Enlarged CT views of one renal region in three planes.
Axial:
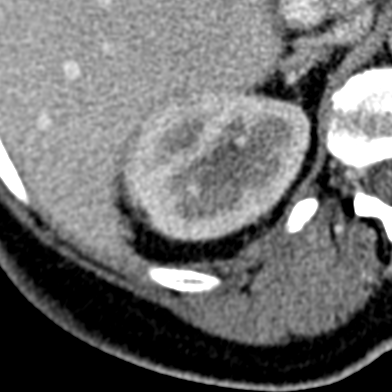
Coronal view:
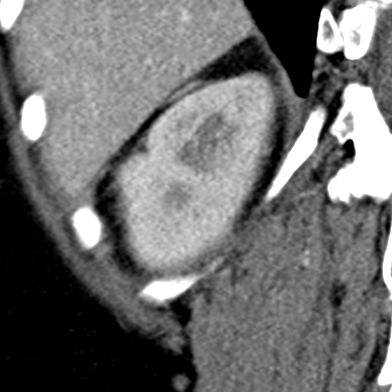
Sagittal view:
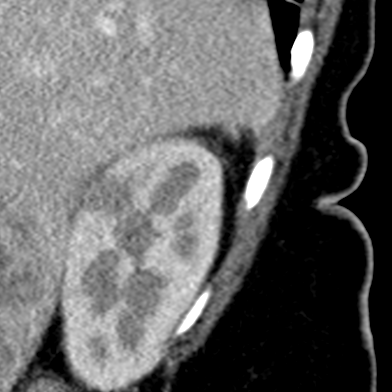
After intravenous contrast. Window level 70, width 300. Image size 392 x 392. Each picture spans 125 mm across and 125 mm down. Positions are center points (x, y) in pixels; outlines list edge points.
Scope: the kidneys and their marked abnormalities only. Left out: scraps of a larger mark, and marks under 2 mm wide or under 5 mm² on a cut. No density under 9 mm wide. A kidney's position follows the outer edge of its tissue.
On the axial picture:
Right kidney tissue: outline (214, 88) (265, 100) (280, 100) (286, 105) (295, 107) (308, 122) (309, 134) (304, 156) (296, 175) (290, 181) (280, 201) (269, 212) (255, 219) (248, 225) (236, 228) (212, 240) (185, 241) (180, 237) (163, 235) (153, 226) (148, 225) (146, 212) (140, 207) (134, 206) (128, 196) (126, 190) (128, 165) (134, 143) (153, 113) (176, 95) (196, 89); the slice crosses its upper pole.
Right renal focal abnormality, at center (139, 214); only its edge is cut here.
Right renal focal abnormality, at center (192, 127); only its edge is cut here.
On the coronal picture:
Right kidney tissue: outline (247, 75) (257, 75) (265, 78) (270, 83) (276, 95) (276, 109) (272, 116) (269, 132) (265, 141) (267, 151) (259, 175) (249, 195) (230, 224) (222, 231) (213, 249) (205, 258) (179, 271) (171, 272) (152, 269) (145, 265) (135, 252) (135, 244) (125, 208) (118, 197) (119, 172) (134, 156) (145, 151) (145, 139) (148, 133) (171, 105) (183, 94) (191, 88) (212, 81).
0.6 x 0.4 cm focal abnormality of the right kidney, lateral part, at center (138, 148).
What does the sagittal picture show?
Right kidney tissue: outline (178, 138) (193, 139) (205, 147) (216, 157) (223, 172) (219, 208) (219, 238) (207, 276) (196, 290) (177, 323) (171, 329) (160, 360) (146, 376) (119, 391) (99, 391) (89, 389) (74, 375) (64, 347) (63, 282) (71, 238) (76, 231) (76, 220) (78, 216) (86, 210) (115, 211) (123, 208) (130, 201) (132, 188) (137, 181) (135, 179) (101, 179) (100, 175) (109, 166) (140, 146).
- The right kidney has a focal abnormality of 2.2 x 1.2 cm, anterior part, at center (105, 195).
- 0.9 x 0.4 cm focal abnormality of the right kidney, posterior part, at center (213, 148).
The focal abnormality at center (139, 214) (axial), center (138, 148) (coronal) and center (213, 148) (sagittal) is one and the same: right kidney, posterolateral part, at the junction of the mid portion and upper pole.